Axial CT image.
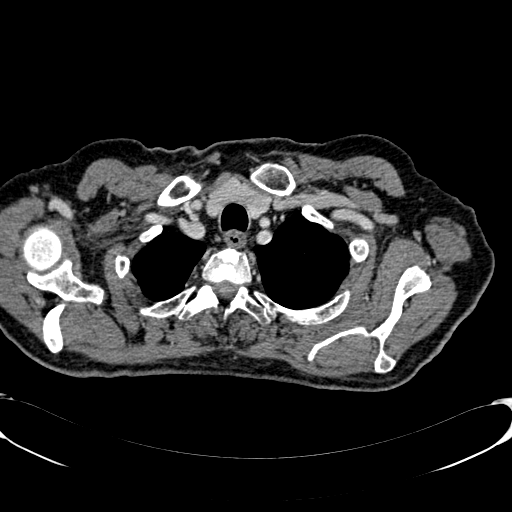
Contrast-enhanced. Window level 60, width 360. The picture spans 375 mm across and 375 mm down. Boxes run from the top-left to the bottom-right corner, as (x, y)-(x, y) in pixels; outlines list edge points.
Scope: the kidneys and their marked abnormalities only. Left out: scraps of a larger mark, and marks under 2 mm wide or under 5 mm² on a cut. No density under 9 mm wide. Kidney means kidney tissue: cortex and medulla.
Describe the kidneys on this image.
This slice is roughly 25 cm above the level of the kidneys and shows no kidney.